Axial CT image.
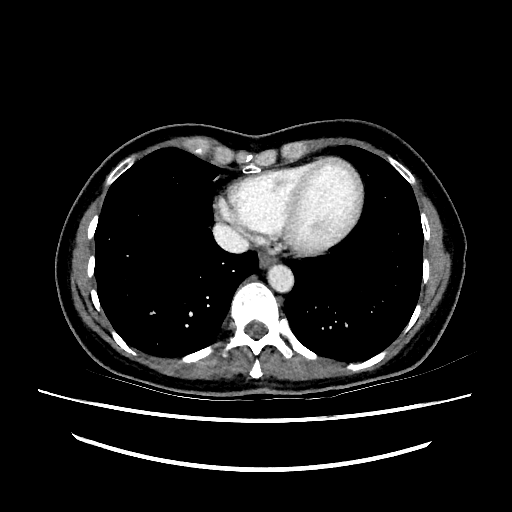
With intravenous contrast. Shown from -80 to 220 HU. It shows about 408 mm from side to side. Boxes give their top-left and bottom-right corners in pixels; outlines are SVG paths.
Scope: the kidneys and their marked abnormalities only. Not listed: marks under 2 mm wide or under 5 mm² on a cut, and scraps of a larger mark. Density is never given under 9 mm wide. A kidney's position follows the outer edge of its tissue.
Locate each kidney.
No kidney is on this slice, which lies roughly 5 cm above the level of the kidneys.
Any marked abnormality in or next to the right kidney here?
No.
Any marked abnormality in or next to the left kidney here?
No.